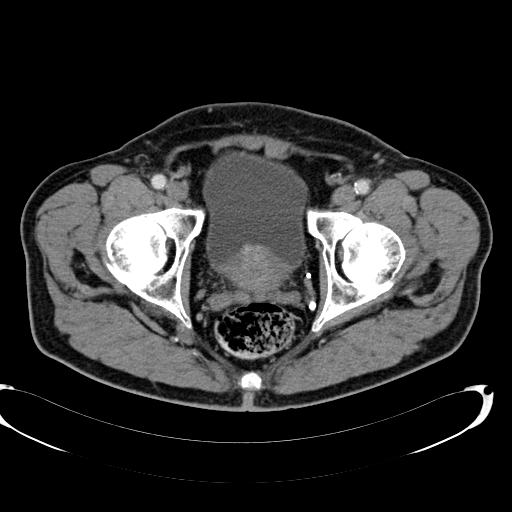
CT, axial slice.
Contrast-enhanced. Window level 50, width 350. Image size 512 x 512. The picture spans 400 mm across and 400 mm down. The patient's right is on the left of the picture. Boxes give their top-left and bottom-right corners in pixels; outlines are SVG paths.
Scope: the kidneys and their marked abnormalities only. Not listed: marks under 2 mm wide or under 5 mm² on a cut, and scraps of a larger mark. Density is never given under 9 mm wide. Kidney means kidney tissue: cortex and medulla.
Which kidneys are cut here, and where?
This slice is about 16 cm below the level of the kidney and shows no kidney.
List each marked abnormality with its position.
None.